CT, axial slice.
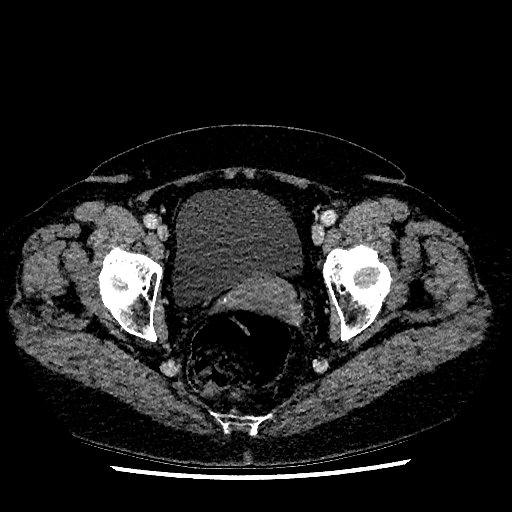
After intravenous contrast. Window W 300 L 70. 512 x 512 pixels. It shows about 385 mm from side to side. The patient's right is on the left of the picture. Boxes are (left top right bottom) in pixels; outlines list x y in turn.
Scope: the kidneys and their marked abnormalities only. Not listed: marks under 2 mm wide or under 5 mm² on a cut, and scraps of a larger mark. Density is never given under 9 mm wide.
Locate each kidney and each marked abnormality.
The slice lies below the level of the kidneys, by about 16 cm; no kidney tissue is cut.